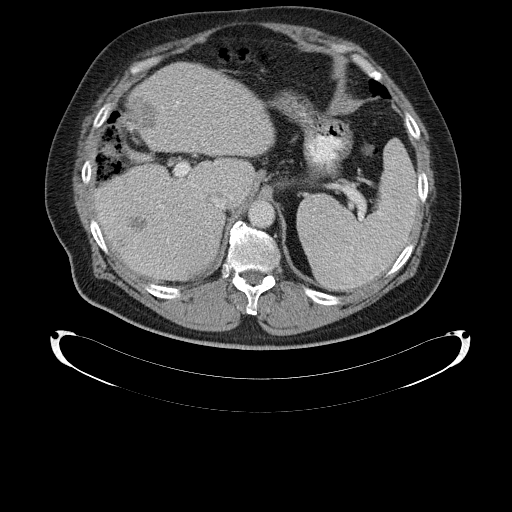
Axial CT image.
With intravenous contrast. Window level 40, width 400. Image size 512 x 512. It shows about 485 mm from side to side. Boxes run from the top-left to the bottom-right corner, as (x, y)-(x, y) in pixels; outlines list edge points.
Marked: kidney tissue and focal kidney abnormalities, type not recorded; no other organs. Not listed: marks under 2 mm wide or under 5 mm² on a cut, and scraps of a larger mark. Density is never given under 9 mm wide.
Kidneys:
This slice is less than 3 cm above the level of the kidneys and shows no kidney.